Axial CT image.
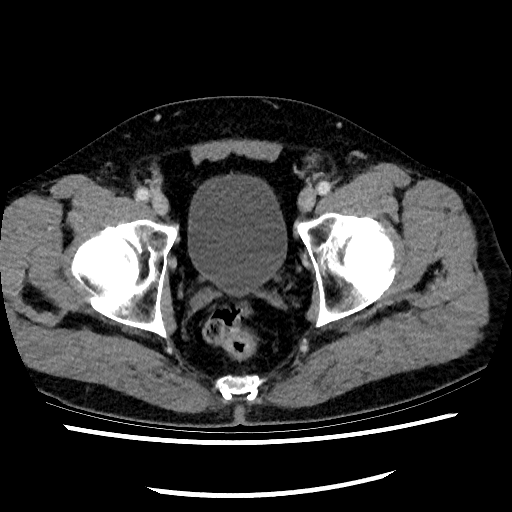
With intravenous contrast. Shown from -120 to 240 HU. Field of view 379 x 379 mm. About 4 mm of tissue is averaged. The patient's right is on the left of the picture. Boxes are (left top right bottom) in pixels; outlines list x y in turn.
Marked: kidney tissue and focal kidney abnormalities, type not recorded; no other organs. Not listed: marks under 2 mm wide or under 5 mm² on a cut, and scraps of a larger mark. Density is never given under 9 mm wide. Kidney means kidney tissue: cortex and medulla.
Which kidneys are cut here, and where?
No kidney is on this slice, which lies about 17 cm below the level of the kidneys.
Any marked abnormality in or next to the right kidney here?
No.
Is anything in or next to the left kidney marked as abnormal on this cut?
No.